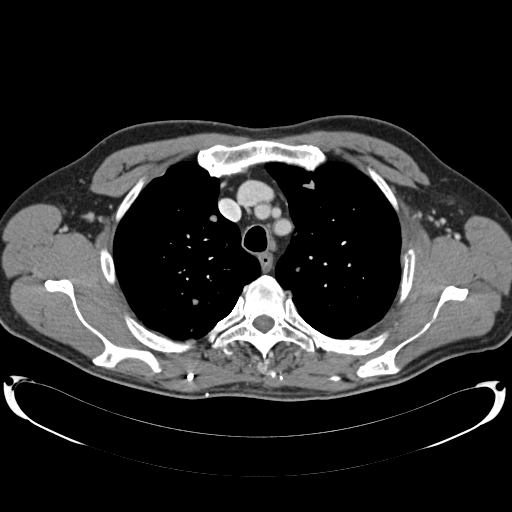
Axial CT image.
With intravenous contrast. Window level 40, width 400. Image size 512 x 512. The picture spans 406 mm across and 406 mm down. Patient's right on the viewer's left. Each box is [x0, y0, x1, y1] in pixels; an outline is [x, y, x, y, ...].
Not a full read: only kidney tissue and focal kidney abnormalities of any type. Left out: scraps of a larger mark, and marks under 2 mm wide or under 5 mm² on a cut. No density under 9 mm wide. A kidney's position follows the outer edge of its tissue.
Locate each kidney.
No kidney is on this slice, which lies about 23 cm above the level of the kidneys.
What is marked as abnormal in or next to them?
None.